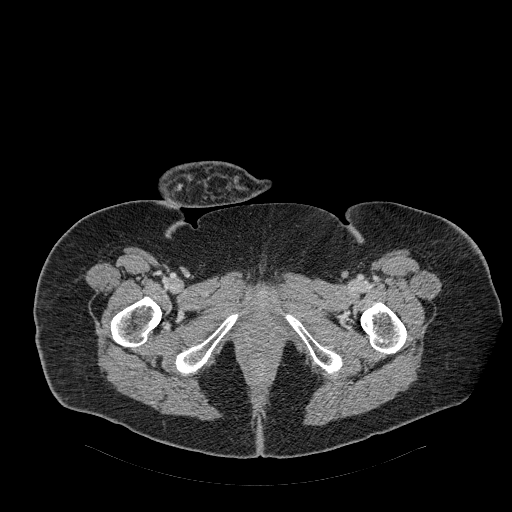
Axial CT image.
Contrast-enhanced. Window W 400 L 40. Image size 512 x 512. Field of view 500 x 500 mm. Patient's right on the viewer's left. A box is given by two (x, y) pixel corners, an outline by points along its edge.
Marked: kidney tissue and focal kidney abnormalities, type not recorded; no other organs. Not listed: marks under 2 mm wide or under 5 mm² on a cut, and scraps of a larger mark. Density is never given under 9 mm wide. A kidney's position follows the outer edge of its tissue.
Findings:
The slice lies below the level of the kidneys, by roughly 26 cm; no kidney tissue is cut.